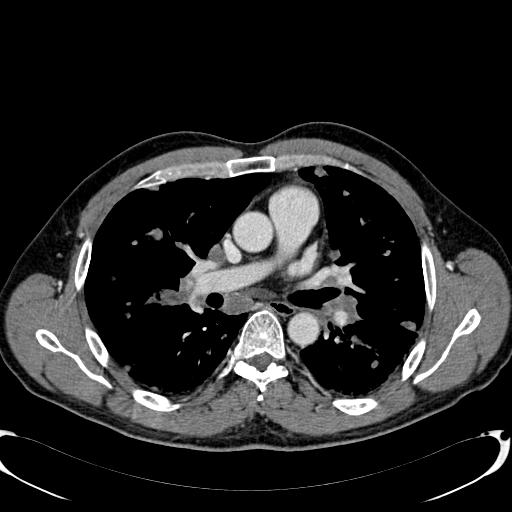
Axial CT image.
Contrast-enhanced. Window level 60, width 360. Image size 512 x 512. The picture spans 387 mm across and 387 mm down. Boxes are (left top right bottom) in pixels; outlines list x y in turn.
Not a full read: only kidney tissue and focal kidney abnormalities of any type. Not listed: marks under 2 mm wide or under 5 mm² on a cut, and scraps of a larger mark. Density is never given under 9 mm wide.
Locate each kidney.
The slice lies above the level of the kidney, by about 13 cm; no kidney tissue is cut.
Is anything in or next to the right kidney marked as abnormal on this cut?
No.
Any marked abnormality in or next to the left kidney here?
No.